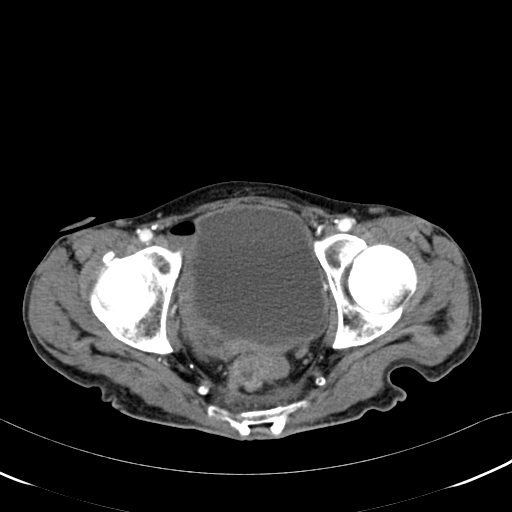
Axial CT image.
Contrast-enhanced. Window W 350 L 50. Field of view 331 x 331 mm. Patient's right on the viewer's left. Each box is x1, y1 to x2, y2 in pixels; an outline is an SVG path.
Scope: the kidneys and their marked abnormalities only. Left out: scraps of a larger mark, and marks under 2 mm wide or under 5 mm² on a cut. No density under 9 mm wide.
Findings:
The slice lies below the level of the kidneys, by about 18 cm; no kidney tissue is cut.